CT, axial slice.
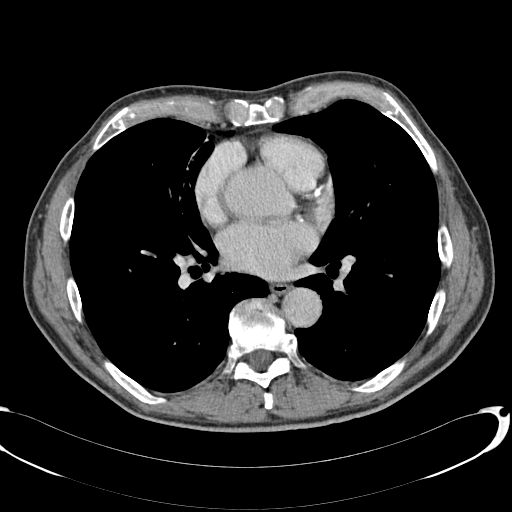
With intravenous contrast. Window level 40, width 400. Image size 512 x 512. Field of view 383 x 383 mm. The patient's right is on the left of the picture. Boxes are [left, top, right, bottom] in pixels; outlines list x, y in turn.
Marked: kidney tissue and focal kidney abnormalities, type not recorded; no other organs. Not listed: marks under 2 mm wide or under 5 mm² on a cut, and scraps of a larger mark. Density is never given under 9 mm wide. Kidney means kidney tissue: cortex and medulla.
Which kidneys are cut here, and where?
The slice lies above the level of the kidneys, by about 13 cm; no kidney tissue is cut.
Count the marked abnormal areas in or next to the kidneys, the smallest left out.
None.